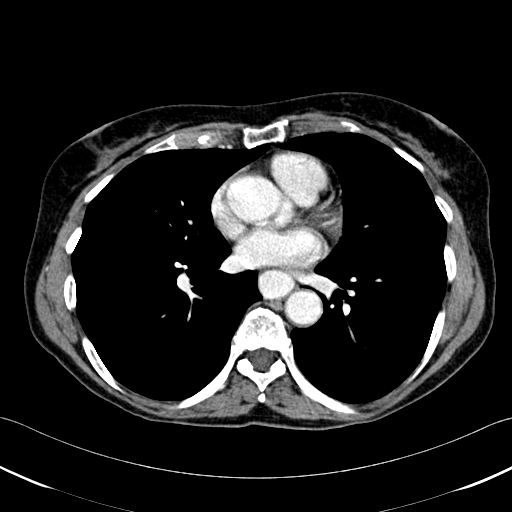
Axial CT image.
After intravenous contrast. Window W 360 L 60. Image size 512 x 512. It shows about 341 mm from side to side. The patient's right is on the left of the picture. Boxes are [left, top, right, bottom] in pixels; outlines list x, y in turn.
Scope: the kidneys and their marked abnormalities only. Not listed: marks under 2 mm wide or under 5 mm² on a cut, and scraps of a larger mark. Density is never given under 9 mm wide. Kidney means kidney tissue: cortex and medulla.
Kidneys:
The slice lies above the level of the kidneys, by roughly 8 cm; no kidney tissue is cut.